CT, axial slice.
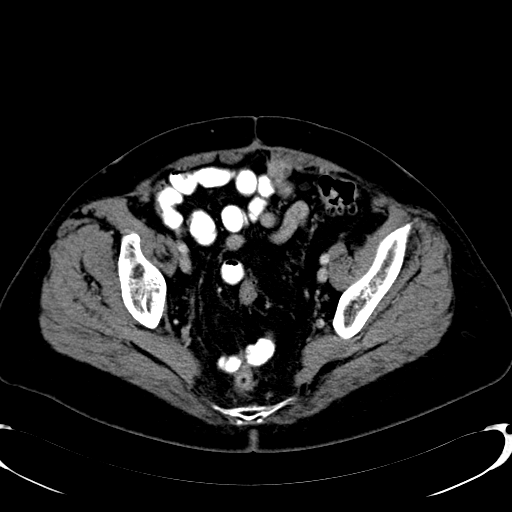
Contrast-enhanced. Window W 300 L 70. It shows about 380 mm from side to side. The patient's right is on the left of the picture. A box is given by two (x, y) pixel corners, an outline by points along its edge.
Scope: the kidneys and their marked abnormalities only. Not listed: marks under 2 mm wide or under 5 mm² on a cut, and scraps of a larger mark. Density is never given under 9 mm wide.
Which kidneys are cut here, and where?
This slice is about 11 cm below the level of the kidneys and shows no kidney.
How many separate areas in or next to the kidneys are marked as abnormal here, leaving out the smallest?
None.